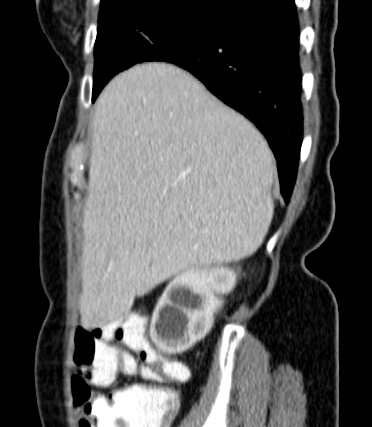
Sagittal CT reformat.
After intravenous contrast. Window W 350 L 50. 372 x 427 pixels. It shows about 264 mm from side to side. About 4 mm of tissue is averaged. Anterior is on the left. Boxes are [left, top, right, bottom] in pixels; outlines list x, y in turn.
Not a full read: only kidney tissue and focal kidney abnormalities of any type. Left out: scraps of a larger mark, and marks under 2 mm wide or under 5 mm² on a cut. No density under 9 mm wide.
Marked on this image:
Right kidney [147, 264, 239, 355].